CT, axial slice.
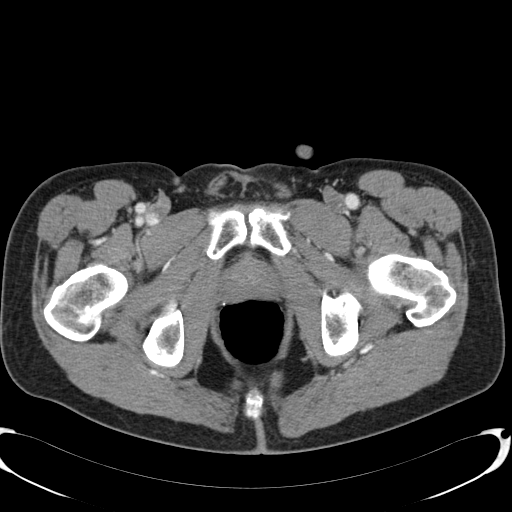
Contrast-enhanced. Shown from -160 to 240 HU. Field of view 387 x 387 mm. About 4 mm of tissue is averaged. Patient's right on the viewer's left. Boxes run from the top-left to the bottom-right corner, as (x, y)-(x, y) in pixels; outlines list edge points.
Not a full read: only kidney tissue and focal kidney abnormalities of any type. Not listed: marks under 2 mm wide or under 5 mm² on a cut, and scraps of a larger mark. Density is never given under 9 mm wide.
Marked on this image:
This slice is about 25 cm below the level of the kidney and shows no kidney.